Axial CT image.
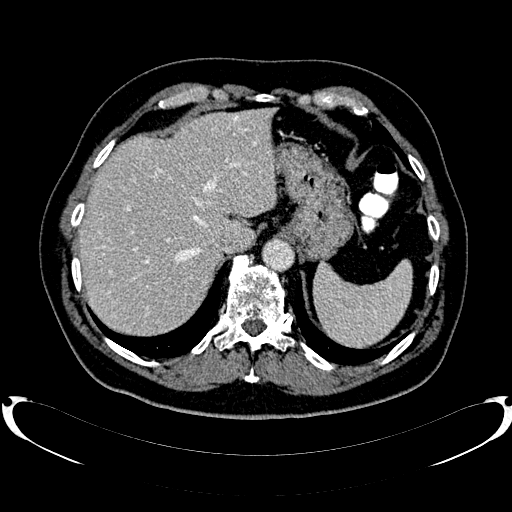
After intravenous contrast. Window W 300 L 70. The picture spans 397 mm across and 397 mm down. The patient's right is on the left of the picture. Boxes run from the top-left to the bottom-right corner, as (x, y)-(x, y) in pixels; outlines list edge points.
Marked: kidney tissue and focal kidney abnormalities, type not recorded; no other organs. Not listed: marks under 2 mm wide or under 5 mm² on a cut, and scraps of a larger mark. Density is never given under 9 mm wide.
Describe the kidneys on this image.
This slice is roughly 5 cm above the level of the kidneys and shows no kidney.